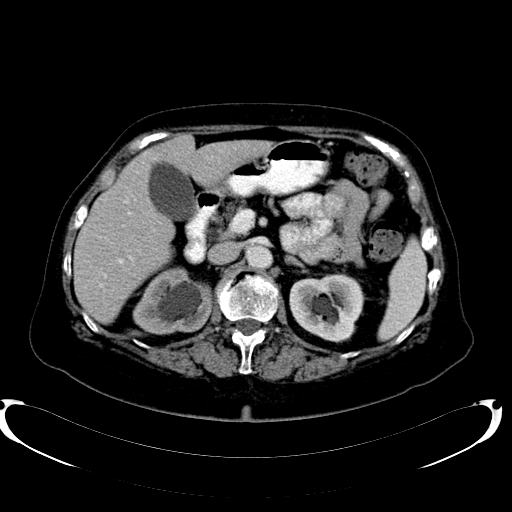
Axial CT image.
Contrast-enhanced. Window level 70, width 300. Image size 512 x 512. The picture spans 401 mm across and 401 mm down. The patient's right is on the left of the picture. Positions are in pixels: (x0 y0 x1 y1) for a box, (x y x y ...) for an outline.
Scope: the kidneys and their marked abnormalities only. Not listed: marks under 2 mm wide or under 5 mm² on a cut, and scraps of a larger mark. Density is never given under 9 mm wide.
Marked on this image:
Right kidney tissue: outline (170 268 178 268 182 272 183 269 187 272 187 283 180 283 170 289 167 299 163 304 163 314 168 320 183 320 196 311 201 300 201 292 197 289 198 284 206 284 211 292 212 310 205 325 196 332 174 331 169 334 155 334 146 331 133 320 134 311 140 302 147 286 159 274); the slice crosses its mid portion. Left kidney tissue: outline (329 275 342 275 350 277 359 283 361 290 363 291 363 310 361 311 359 318 356 320 355 331 349 340 340 342 324 340 323 338 314 335 313 333 306 331 304 328 301 327 291 313 290 291 294 283 301 280 307 280 308 278 321 280 323 277).
No focal abnormality is marked in either kidney on this image.